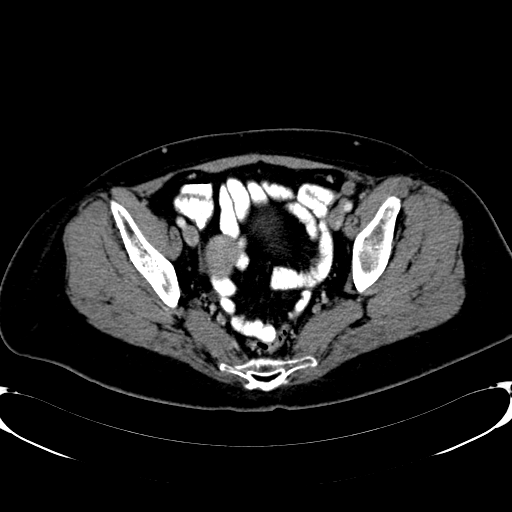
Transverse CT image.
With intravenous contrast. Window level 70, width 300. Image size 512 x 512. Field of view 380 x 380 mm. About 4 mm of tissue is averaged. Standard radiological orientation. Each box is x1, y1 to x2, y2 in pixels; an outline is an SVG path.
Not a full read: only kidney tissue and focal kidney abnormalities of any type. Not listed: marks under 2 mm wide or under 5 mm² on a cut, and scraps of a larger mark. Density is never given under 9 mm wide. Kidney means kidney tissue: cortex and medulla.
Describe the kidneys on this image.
The slice lies below the level of the kidney, by about 11 cm; no kidney tissue is cut.